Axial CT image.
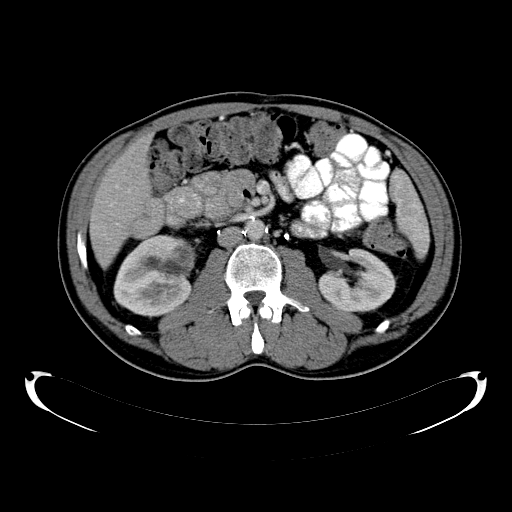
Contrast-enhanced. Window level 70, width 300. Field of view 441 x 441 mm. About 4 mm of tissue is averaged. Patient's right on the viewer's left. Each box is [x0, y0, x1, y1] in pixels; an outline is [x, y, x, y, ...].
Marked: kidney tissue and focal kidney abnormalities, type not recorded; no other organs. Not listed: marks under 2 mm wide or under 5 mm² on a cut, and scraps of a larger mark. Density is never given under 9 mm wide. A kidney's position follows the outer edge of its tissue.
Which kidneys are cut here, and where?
Right kidney tissue: outline [157, 236, 171, 236, 174, 238, 186, 240, 188, 245, 179, 244, 176, 247, 176, 255, 184, 262, 186, 262, 191, 257, 192, 251, 196, 254, 194, 267, 189, 271, 187, 269, 182, 268, 181, 263, 178, 261, 171, 262, 166, 266, 165, 270, 165, 273, 167, 275, 186, 275, 186, 278, 191, 287, 191, 293, 190, 291, 186, 300, 179, 307, 170, 312, 164, 313, 163, 315, 157, 317, 147, 317, 132, 312, 127, 308, 124, 308, 116, 301, 113, 292, 117, 273, 120, 270, 120, 267, 124, 259, 144, 240], cut through its mid portion. Left kidney tissue: outline [353, 248, 359, 248, 360, 250, 365, 250, 374, 254, 389, 267, 392, 274, 395, 277, 396, 288, 394, 294, 380, 308, 372, 311, 347, 312, 340, 310, 325, 300, 322, 294, 320, 293, 320, 276, 330, 272, 345, 279, 350, 287, 354, 287, 358, 285, 358, 282, 361, 278, 360, 274, 364, 273, 366, 270, 364, 267, 356, 264, 355, 262, 349, 259, 348, 252]; the slice crosses its mid portion.
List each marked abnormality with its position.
17 x 14 mm focal abnormality of the right kidney, anteromedial part, at [175, 243, 193, 263]; about 40 HU inside, darker than the nearby kidney tissue (about 75 HU).